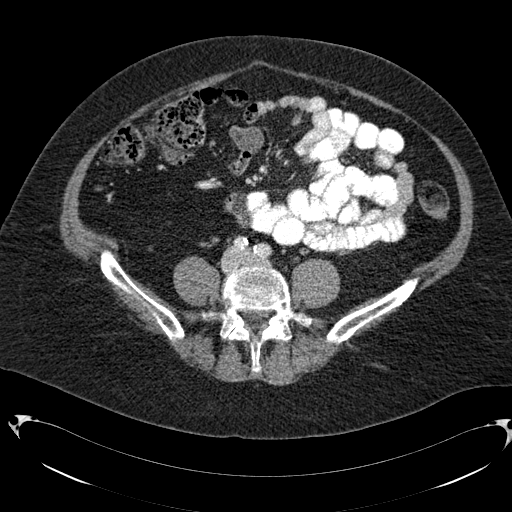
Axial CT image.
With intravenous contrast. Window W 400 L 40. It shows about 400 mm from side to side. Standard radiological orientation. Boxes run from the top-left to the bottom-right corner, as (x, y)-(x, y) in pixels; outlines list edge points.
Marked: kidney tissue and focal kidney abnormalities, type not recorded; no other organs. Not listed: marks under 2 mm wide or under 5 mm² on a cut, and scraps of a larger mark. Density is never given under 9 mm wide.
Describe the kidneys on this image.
This slice is less than 3 cm below the level of the kidneys and shows no kidney.